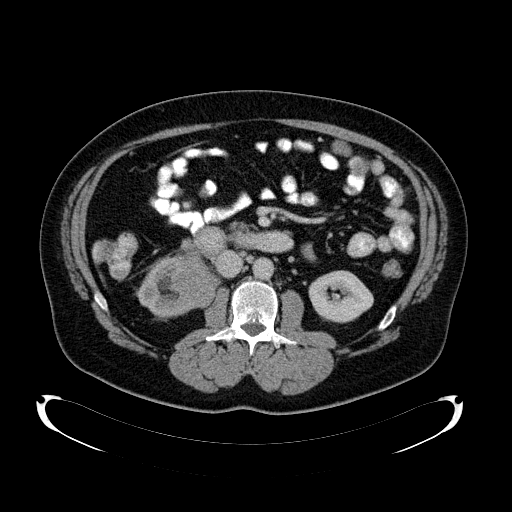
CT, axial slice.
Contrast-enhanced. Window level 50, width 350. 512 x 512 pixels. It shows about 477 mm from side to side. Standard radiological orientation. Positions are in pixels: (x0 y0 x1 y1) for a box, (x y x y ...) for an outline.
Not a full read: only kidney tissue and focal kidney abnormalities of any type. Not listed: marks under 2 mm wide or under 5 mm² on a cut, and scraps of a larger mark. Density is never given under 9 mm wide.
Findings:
Right kidney tissue: outline (179 255 188 257 188 260 180 267 181 282 178 285 179 291 184 295 188 302 197 306 185 313 174 316 159 316 147 307 142 305 139 299 139 291 153 267 167 258 176 257). Left kidney (307 269 376 325).
The right kidney has a focal abnormality of 5.2 x 3.8 cm, medial part, outline (187 255 198 256 205 264 206 268 212 271 210 273 214 276 214 278 219 281 215 285 214 289 211 292 213 294 208 303 208 307 198 307 187 302 184 296 179 292 178 284 181 281 180 266 188 259 189 258 186 257); mean about 65 HU, similar to the adjacent parenchyma (65 HU).
No focal abnormality is marked in the left kidney on this image.